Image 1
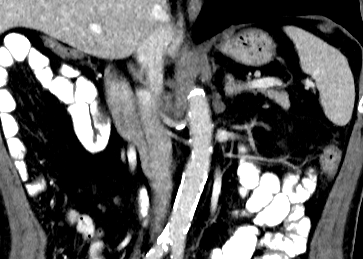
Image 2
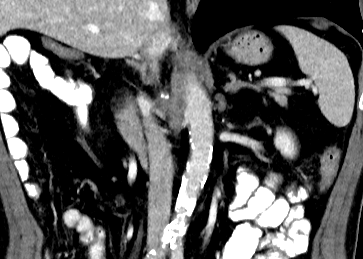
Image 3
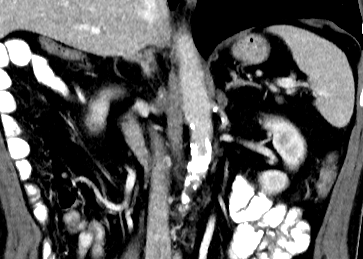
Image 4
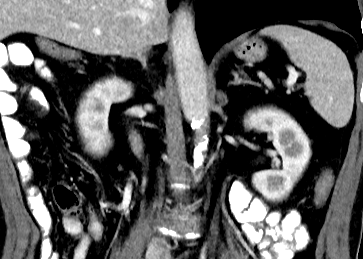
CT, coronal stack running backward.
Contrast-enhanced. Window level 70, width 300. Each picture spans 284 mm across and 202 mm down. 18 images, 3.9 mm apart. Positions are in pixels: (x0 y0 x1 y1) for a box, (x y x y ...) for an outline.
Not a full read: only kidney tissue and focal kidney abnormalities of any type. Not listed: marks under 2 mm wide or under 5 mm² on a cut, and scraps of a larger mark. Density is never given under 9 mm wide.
Left kidney: first seen on image 2. Right kidney: first seen on image 3. Image 3: right kidney (83 86 124 133). No abnormality is marked on images 1 to 4.
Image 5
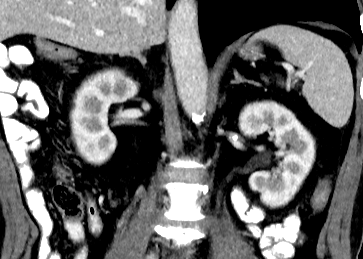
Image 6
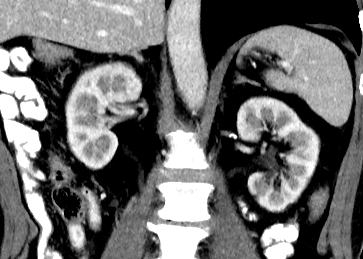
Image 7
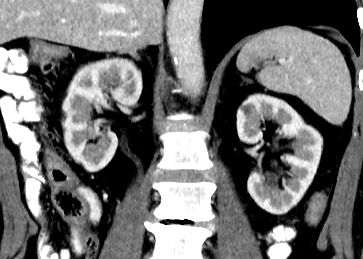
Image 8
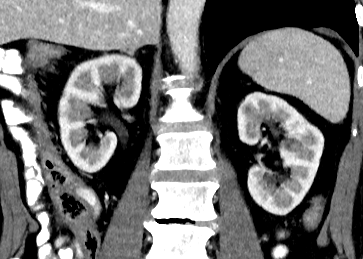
On image 8, right kidney (56 52 145 175) and left kidney (235 90 327 217). No abnormality is marked on images 5 to 8.
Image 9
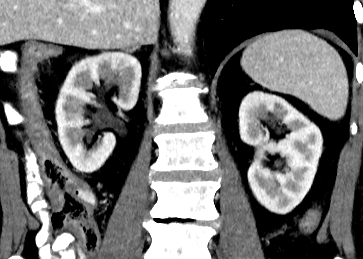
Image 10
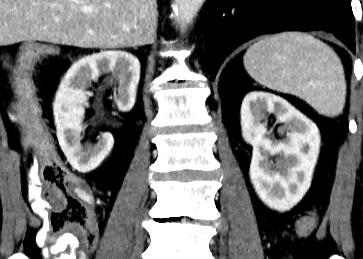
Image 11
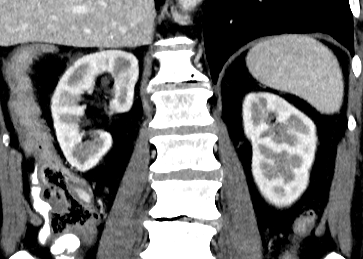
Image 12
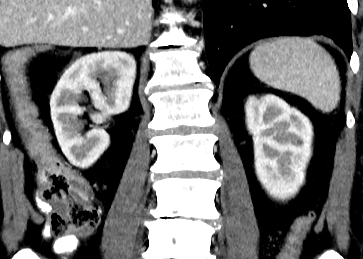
Image 12: right kidney (48 48 139 170) and left kidney (242 92 316 200). Images 9 to 12: no abnormality recorded.
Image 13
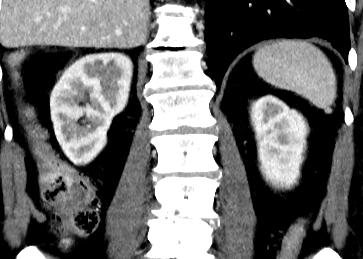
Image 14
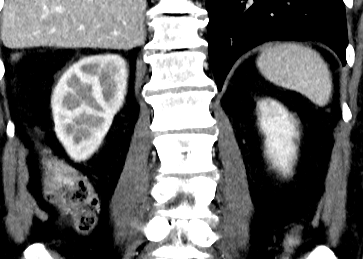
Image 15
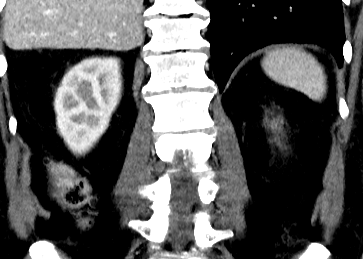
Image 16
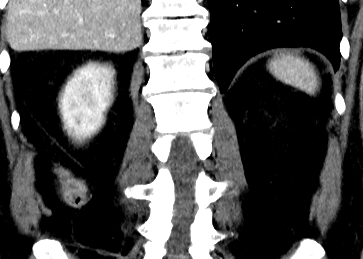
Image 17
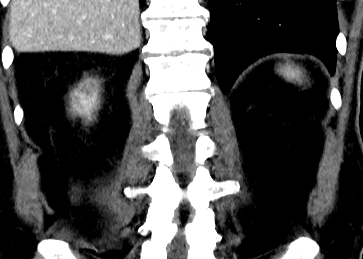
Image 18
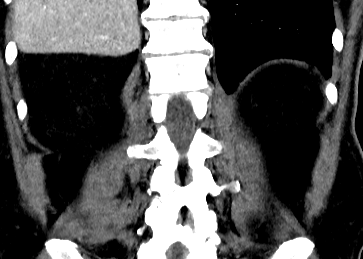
Image 13: right kidney (48 50 135 167) and left kidney (246 93 311 191). No abnormality is marked on images 13 to 18. Left kidney: last seen on image 15. Right kidney: last seen on image 17.
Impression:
Right kidney: about 10 cm long, about 160 mL of kidney tissue, no marked abnormalities.
The left kidney measures about 10 cm from pole to pole (tissue volume about 140 mL), with no marked abnormalities.